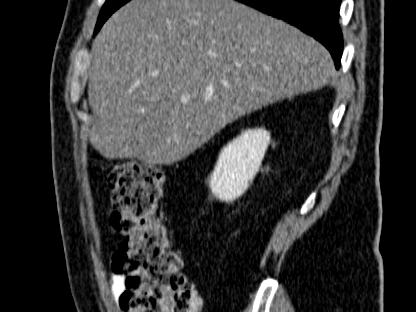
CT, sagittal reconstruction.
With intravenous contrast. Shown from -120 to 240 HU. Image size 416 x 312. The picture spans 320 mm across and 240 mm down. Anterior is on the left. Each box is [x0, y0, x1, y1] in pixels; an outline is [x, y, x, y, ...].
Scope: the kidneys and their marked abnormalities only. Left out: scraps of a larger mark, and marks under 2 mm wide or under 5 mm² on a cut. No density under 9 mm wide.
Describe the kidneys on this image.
Right kidney tissue: outline [245, 129, 267, 129, 270, 131, 266, 154, 258, 172, 253, 179, 250, 179, 247, 182, 249, 184, 249, 189, 234, 201, 222, 201, 212, 191, 212, 187, 210, 185, 212, 172, 216, 160, 219, 158, 222, 149, 233, 140, 241, 131].
Abnormality of the right kidney, at [246, 178, 253, 186]; smaller than 5 mm in this plane.